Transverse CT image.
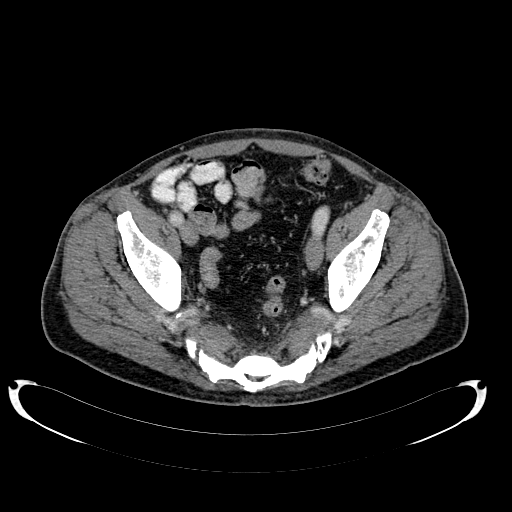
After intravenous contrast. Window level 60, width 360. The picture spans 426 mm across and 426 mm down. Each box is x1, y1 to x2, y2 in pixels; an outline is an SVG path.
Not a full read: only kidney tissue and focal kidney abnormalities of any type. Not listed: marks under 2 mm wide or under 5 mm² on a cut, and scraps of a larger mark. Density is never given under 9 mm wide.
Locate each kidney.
No kidney is on this slice, which lies roughly 11 cm below the level of the kidneys.
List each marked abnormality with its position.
None.